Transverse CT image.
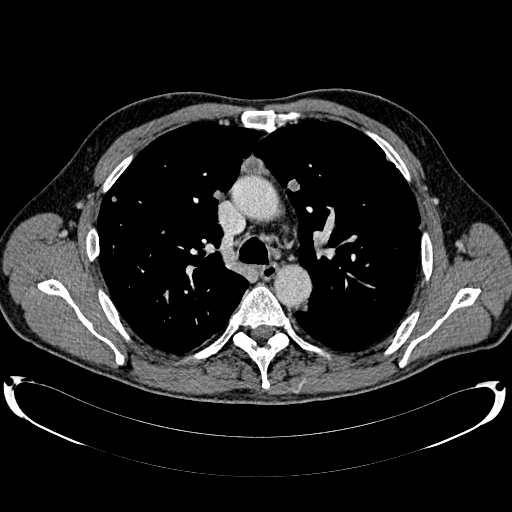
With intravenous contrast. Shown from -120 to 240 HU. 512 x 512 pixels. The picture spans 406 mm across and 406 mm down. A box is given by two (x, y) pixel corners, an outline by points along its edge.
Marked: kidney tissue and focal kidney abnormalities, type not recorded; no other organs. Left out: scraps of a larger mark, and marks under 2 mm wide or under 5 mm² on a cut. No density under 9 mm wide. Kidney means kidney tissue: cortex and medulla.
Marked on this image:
The slice lies above the level of the kidneys, by roughly 19 cm; no kidney tissue is cut.